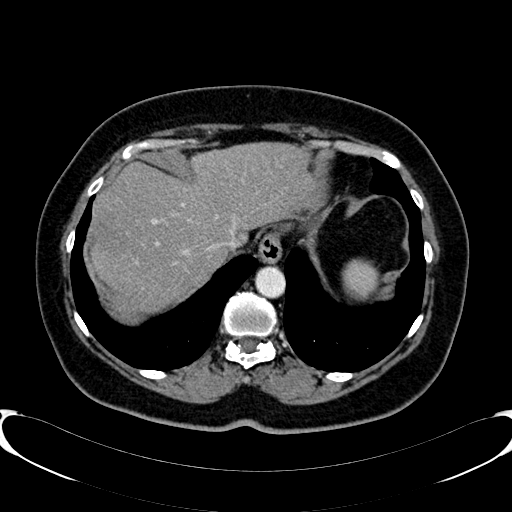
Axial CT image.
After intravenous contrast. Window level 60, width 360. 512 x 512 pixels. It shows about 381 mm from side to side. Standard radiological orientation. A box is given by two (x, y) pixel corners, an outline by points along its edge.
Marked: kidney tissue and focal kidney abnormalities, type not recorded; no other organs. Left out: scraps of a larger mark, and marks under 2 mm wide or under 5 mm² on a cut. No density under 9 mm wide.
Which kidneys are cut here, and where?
The slice lies above the level of the kidneys, by about 5 cm; no kidney tissue is cut.
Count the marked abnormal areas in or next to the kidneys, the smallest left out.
None.